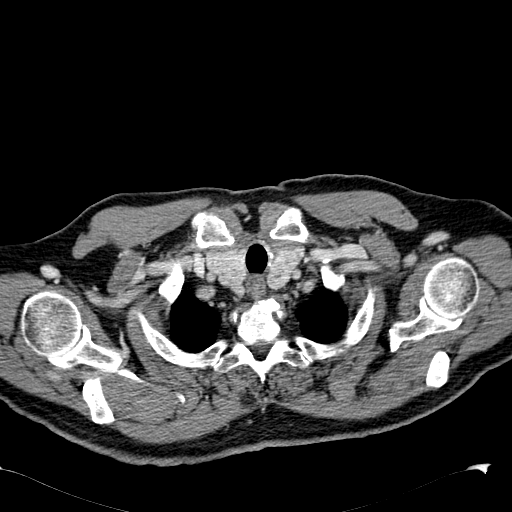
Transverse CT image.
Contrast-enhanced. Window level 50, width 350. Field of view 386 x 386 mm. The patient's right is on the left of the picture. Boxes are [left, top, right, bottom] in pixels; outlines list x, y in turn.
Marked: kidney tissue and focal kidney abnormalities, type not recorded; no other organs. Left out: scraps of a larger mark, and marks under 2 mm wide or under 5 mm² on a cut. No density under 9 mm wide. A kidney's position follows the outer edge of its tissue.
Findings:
No kidney is on this slice, which lies roughly 30 cm above the level of the kidney.